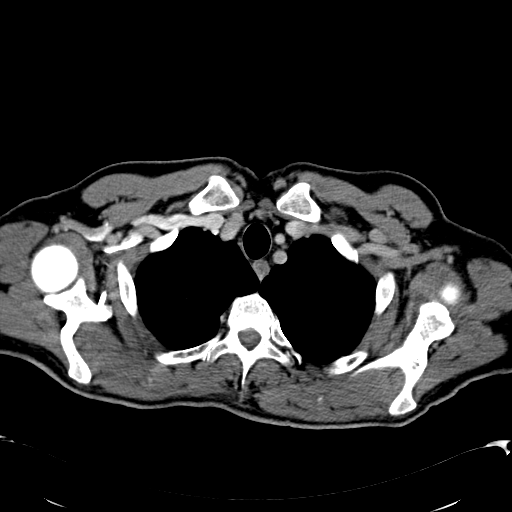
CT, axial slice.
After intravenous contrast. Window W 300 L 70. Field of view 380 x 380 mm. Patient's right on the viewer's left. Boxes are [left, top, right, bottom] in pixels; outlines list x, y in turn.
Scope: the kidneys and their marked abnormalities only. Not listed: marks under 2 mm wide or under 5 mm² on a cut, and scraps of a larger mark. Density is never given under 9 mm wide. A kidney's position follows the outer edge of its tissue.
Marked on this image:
The slice lies above the level of the kidneys, by about 23 cm; no kidney tissue is cut.